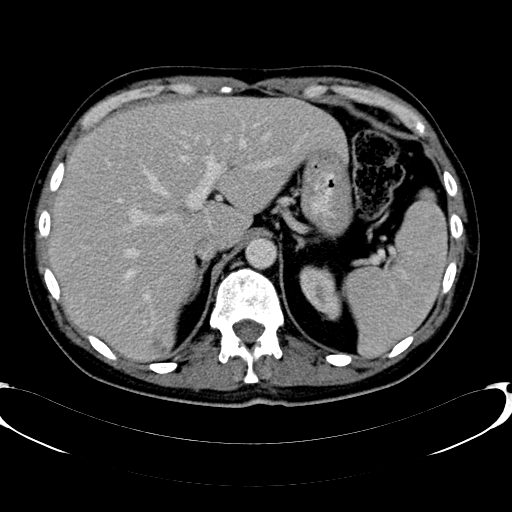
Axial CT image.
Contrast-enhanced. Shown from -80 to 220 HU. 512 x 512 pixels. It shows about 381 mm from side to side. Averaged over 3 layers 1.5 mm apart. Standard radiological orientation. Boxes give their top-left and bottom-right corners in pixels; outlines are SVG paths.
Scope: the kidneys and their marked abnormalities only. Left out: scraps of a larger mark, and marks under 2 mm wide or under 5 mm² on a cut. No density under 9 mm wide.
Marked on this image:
The right kidney is not seen on this cut. Left kidney x1=298 y1=265 x2=342 y2=322; the slice crosses its upper pole.
The left kidney shows no marked focal lesion here.